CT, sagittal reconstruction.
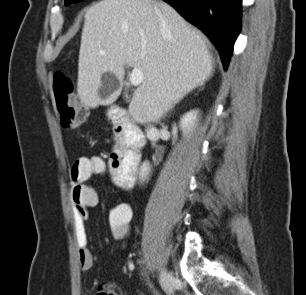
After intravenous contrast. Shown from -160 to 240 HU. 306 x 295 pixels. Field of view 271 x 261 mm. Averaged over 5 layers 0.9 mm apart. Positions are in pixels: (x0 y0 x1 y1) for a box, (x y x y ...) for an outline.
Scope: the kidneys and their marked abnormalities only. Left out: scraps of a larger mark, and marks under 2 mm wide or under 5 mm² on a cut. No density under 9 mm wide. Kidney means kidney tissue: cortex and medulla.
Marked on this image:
Right kidney tissue: in two parts, outline (145 162 148 162 150 164 149 175 148 178 145 181 140 181 137 178 138 172 142 164) and outline (192 110 198 112 198 119 195 125 189 131 184 131 180 126 181 119 186 113).
The right kidney shows no marked focal lesion here.